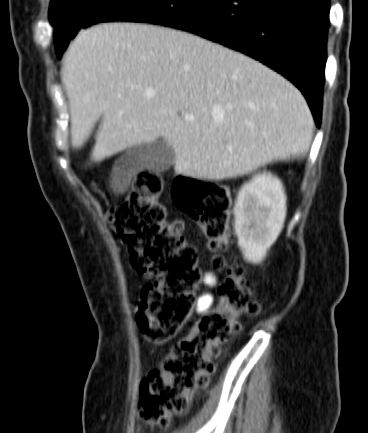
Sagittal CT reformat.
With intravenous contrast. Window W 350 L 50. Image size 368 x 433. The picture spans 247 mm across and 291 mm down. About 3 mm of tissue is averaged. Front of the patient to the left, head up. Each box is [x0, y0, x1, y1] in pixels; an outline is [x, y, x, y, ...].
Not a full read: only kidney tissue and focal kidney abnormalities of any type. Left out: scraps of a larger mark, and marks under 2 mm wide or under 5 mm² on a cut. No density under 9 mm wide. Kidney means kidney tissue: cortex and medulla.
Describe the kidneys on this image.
Right kidney [232, 171, 288, 263].